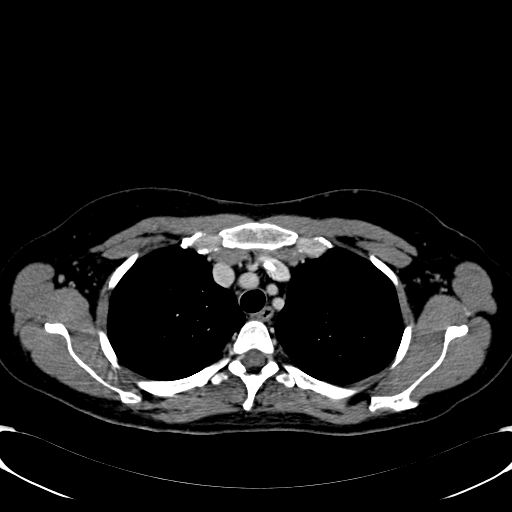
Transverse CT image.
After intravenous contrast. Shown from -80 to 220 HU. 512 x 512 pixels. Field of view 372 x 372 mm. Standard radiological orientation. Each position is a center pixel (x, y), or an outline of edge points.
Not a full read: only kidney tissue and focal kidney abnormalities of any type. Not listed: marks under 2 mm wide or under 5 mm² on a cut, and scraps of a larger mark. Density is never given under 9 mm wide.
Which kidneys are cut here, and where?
No kidney is on this slice, which lies about 18 cm above the level of the kidneys.
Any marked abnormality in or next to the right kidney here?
No.
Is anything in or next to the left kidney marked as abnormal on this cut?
No.